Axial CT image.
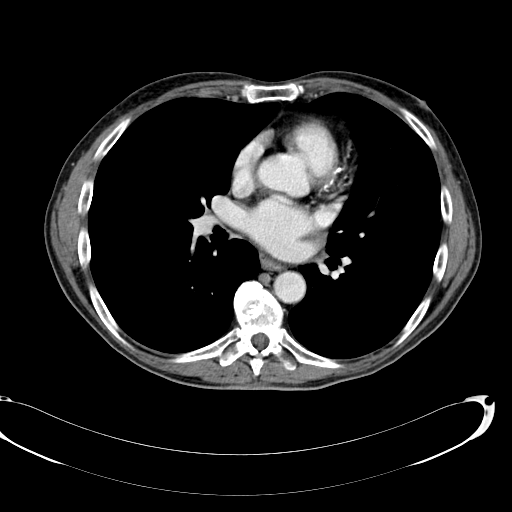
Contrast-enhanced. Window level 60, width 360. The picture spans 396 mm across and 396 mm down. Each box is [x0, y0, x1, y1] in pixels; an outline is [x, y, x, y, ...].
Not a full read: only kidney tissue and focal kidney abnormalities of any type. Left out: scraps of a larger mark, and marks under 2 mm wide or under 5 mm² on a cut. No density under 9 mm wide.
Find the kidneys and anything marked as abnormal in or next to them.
No kidney is on this slice, which lies about 11 cm above the level of the kidney.